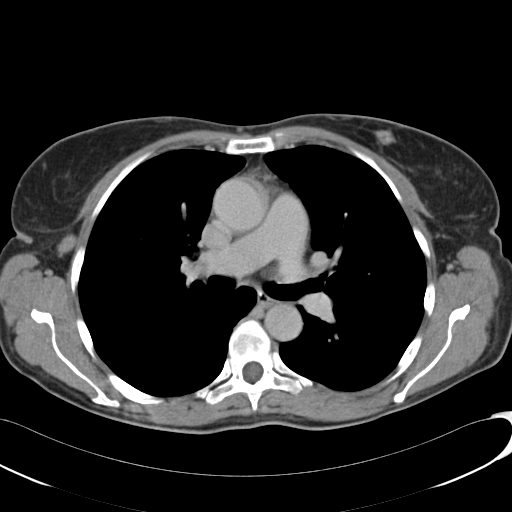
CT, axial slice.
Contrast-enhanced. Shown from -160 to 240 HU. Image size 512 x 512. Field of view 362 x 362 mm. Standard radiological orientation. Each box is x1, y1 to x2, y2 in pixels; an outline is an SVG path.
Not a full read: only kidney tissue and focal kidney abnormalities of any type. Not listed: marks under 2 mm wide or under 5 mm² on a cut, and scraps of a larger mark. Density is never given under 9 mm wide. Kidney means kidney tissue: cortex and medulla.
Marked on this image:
The slice lies above the level of the kidneys, by about 12 cm; no kidney tissue is cut.